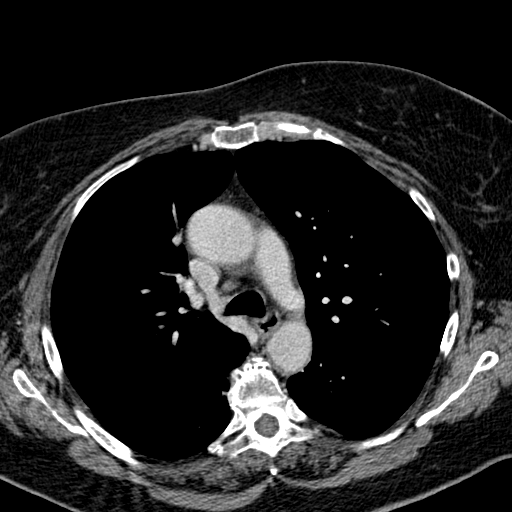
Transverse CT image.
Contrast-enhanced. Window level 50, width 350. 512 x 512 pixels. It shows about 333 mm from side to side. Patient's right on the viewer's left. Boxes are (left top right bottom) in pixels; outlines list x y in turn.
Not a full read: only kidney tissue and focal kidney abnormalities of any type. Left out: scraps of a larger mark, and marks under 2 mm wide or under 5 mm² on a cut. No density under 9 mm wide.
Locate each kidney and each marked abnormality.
This slice is roughly 16 cm above the level of the kidneys and shows no kidney.